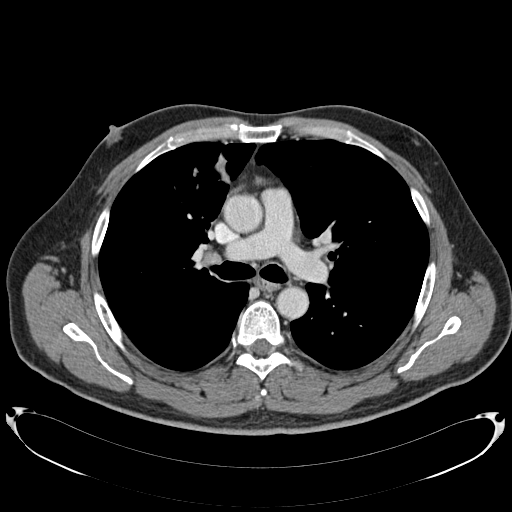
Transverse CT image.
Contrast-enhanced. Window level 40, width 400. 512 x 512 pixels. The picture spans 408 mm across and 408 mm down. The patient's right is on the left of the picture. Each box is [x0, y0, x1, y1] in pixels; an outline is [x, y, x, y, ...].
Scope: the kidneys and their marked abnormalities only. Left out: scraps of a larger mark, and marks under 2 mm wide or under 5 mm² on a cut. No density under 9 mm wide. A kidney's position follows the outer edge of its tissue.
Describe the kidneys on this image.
No kidney is on this slice, which lies about 19 cm above the level of the kidneys.